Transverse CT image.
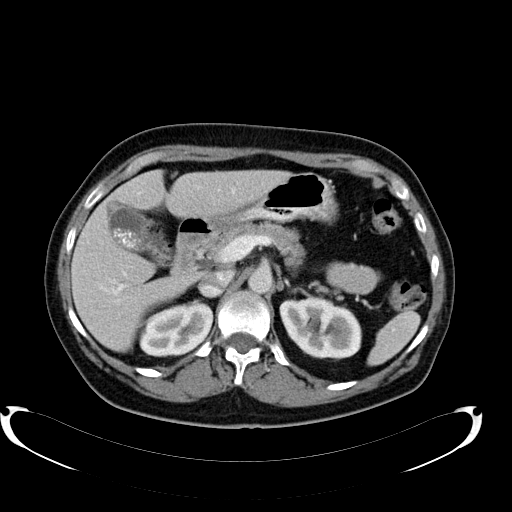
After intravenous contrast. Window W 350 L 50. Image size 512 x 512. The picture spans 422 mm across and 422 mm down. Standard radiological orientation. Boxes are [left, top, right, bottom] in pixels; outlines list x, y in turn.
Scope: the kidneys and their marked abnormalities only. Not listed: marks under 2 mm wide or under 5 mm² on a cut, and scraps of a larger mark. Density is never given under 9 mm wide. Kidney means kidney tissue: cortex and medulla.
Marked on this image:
Right kidney tissue: [139, 301, 215, 357]. The left renal parenchyma is at [278, 296, 362, 360], cut through its upper third.
No focal lesion is recorded in either kidney on this cut.